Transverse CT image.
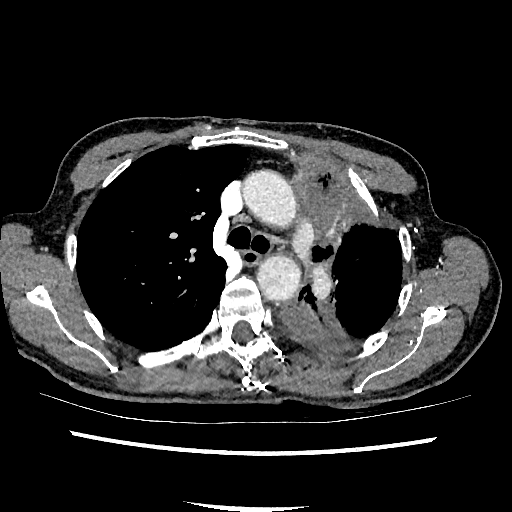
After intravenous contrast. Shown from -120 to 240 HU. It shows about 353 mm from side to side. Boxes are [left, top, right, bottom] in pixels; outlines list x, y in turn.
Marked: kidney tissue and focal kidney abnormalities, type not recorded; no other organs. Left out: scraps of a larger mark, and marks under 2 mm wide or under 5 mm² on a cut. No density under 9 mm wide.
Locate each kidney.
This slice is roughly 17 cm above the level of the kidneys and shows no kidney.
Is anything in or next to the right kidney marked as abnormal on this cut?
No.
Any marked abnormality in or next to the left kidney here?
No.